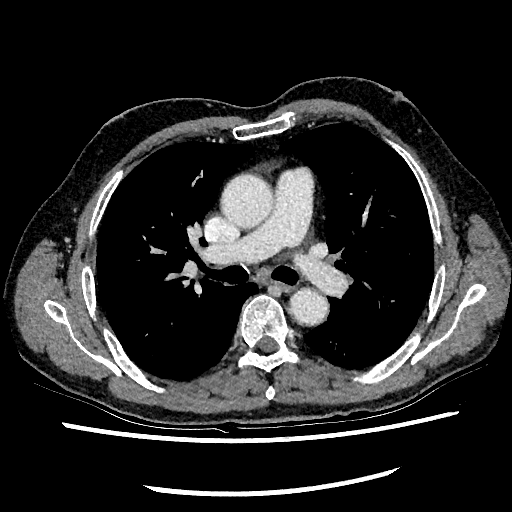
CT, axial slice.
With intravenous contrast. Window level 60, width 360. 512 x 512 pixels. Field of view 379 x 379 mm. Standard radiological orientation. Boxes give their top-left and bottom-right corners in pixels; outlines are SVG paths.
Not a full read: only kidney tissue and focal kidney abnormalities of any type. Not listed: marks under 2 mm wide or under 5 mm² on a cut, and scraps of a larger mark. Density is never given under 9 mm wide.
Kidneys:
The slice lies above the level of the kidneys, by roughly 17 cm; no kidney tissue is cut.